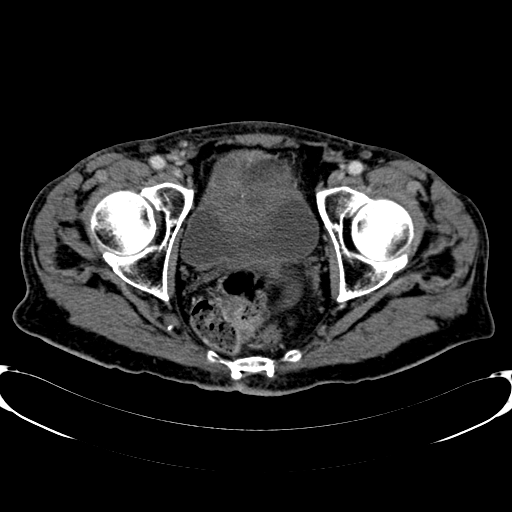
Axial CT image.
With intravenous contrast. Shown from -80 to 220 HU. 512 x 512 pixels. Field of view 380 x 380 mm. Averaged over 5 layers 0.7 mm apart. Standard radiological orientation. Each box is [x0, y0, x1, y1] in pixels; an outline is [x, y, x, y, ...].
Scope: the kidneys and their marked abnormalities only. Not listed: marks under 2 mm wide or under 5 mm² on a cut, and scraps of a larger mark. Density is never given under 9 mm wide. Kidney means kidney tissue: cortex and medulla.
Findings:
No kidney is on this slice, which lies roughly 18 cm below the level of the kidneys.